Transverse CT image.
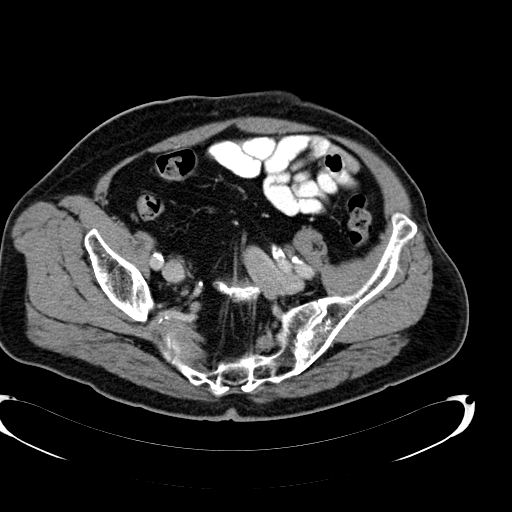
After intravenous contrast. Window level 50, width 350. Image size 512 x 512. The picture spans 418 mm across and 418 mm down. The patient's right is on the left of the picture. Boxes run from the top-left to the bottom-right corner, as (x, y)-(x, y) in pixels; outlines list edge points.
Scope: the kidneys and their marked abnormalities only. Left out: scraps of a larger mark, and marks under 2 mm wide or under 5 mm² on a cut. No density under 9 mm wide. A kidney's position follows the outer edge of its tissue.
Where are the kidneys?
No kidney is on this slice, which lies about 9 cm below the level of the kidneys.
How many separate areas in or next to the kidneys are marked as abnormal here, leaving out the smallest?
None.